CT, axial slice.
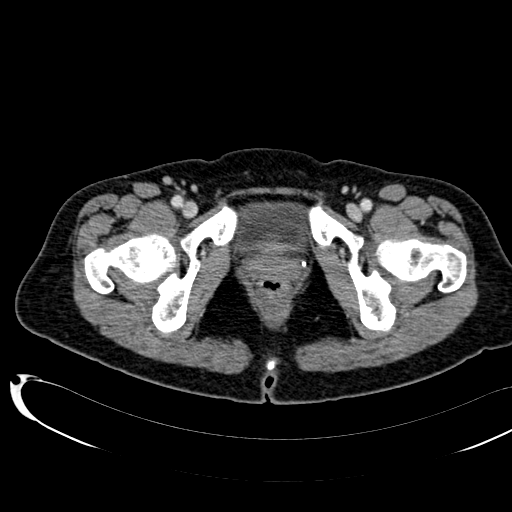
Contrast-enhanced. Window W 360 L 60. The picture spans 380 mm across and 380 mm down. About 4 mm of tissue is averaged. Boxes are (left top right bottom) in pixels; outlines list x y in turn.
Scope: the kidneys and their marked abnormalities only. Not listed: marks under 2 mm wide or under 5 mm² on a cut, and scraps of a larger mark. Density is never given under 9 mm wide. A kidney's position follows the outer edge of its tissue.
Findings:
No kidney is on this slice, which lies about 18 cm below the level of the kidneys.